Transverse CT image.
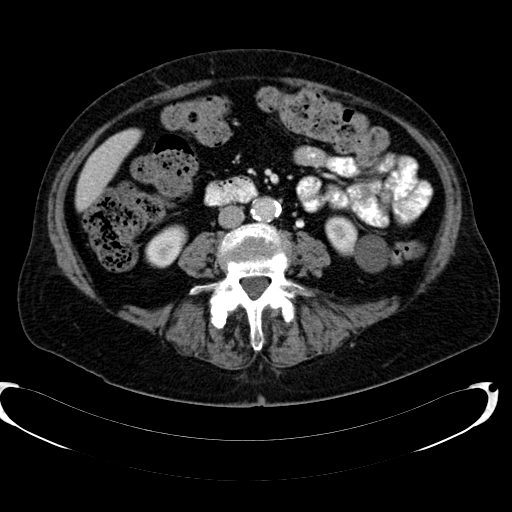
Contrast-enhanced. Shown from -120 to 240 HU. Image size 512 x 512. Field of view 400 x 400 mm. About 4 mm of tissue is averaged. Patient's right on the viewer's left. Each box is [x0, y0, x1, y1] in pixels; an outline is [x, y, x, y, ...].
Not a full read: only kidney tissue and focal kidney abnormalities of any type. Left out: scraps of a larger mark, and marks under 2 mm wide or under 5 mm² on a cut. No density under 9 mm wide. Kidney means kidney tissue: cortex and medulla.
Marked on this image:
Right kidney tissue: outline [174, 225, 179, 225, 184, 229, 184, 231, 186, 232, 186, 241, 184, 242, 178, 256, 175, 258, 172, 264, 166, 266, 165, 268, 159, 268, 158, 266, 152, 264, 148, 260, 146, 253, 148, 244, 152, 239, 158, 236, 165, 229, 173, 227]; the slice crosses its lower third. Left kidney tissue: outline [334, 216, 338, 216, 339, 218, 344, 218, 351, 221, 355, 225, 357, 230, 355, 246, 353, 247, 352, 253, 349, 253, 348, 255, 343, 255, 341, 252, 339, 252, 333, 246, 333, 244, 330, 242, 328, 234, 326, 233, 326, 223, 328, 222, 328, 220, 330, 218, 333, 218]; the slice crosses its lower third.
[{"finding": "focal abnormality", "kidney": "left", "site": "posterolateral part", "size": "29 mm", "density": "mean about 10 HU, near water density", "location": "outline [368, 236, 375, 236, 383, 239, 388, 249, 386, 266, 381, 270, 375, 272, 367, 272, 363, 270, 361, 266, 357, 263, 354, 256, 354, 247, 356, 242]"}]
No focal abnormality is marked in the right kidney on this image.